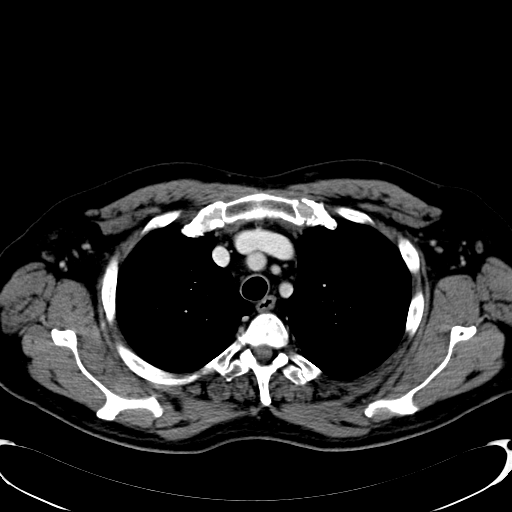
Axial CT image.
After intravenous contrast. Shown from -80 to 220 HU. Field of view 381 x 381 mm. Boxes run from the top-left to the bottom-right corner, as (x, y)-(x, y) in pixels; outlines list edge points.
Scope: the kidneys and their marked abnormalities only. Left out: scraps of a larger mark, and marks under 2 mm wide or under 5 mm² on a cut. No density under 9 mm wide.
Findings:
This slice is about 24 cm above the level of the kidneys and shows no kidney.